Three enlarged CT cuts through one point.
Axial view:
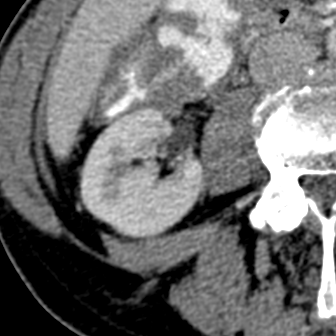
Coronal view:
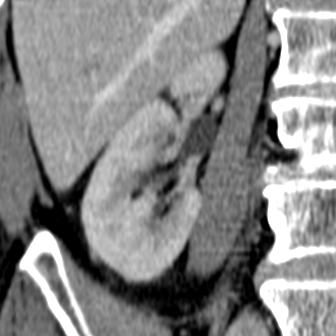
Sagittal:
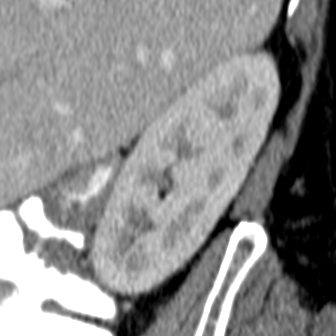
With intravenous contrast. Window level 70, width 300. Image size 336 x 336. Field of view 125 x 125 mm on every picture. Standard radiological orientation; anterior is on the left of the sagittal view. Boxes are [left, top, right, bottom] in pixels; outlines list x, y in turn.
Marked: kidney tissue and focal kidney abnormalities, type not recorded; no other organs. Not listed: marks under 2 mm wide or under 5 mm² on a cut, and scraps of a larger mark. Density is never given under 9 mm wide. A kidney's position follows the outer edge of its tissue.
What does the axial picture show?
Right kidney tissue: outline [142, 108, 154, 108, 168, 118, 173, 125, 173, 135, 171, 139, 161, 139, 157, 147, 157, 163, 159, 165, 157, 173, 159, 177, 161, 179, 163, 176, 168, 176, 173, 173, 173, 169, 177, 166, 177, 155, 183, 149, 186, 149, 187, 146, 192, 146, 194, 150, 194, 157, 197, 158, 198, 164, 201, 166, 201, 174, 203, 176, 201, 192, 194, 200, 192, 208, 182, 219, 178, 221, 177, 224, 172, 225, 171, 228, 164, 230, 162, 233, 157, 235, 134, 235, 131, 233, 125, 233, 123, 230, 114, 228, 113, 225, 105, 223, 102, 219, 95, 217, 89, 211, 88, 207, 81, 203, 81, 169, 84, 167, 84, 161, 87, 159, 89, 151, 93, 148, 95, 139, 97, 139, 103, 132, 106, 125, 113, 123, 124, 113, 132, 109].
- Right renal abnormality, at [129, 156, 144, 169]; smaller than 5 mm in this plane.
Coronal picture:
Right kidney tissue: in two parts, outline [155, 101, 172, 101, 176, 116, 175, 133, 164, 144, 154, 161, 152, 170, 148, 175, 148, 179, 158, 185, 156, 209, 160, 214, 164, 214, 178, 189, 191, 180, 194, 183, 201, 206, 198, 209, 197, 223, 194, 226, 193, 233, 171, 266, 157, 280, 128, 280, 119, 273, 111, 270, 108, 265, 102, 263, 90, 250, 84, 235, 84, 226, 81, 222, 81, 204, 93, 171, 107, 148, 110, 139, 119, 127, 131, 117, 135, 111, 141, 109, 148, 103] and outline [208, 49, 213, 49, 221, 56, 225, 67, 222, 81, 217, 90, 210, 96, 208, 102, 204, 106, 188, 106, 184, 103, 175, 101, 170, 93, 170, 76, 172, 72, 179, 69, 184, 62, 195, 54, 203, 53].
Abnormality of the right kidney, at [128, 189, 143, 201]; under 5 mm on this cut.
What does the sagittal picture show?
Right kidney tissue: outline [261, 53, 270, 54, 277, 61, 279, 69, 279, 100, 272, 112, 272, 120, 269, 124, 268, 133, 260, 145, 258, 157, 253, 161, 252, 166, 239, 185, 238, 191, 233, 199, 217, 222, 205, 235, 193, 255, 172, 273, 168, 279, 162, 281, 157, 288, 152, 289, 141, 297, 125, 297, 113, 289, 108, 288, 91, 262, 90, 237, 93, 223, 102, 213, 105, 200, 113, 189, 117, 173, 123, 168, 123, 159, 133, 148, 145, 127, 157, 118, 161, 111, 174, 101, 178, 95, 182, 94, 189, 86, 193, 85, 202, 77, 206, 71, 211, 70, 219, 62, 223, 61, 232, 54].
- Abnormality of the right kidney, at [157, 189, 168, 201]; under 5 mm on this cut.
Axial [129, 156, 144, 169], coronal [128, 189, 143, 201] and sagittal [157, 189, 168, 201] show the same abnormality: right kidney, at the junction of the lower pole and mid portion, under 5 mm on the axial cut.